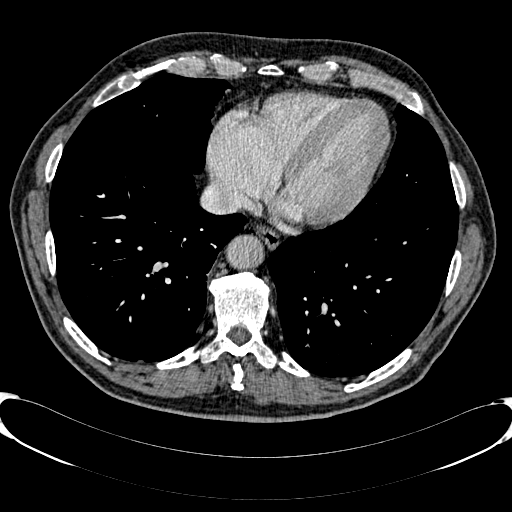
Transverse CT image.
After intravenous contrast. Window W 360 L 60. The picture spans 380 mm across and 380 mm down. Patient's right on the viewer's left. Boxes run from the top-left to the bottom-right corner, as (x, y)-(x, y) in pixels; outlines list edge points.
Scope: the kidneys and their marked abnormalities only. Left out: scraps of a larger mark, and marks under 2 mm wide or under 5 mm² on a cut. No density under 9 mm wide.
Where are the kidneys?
No kidney is on this slice, which lies about 7 cm above the level of the kidneys.
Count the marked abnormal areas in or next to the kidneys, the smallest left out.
None.